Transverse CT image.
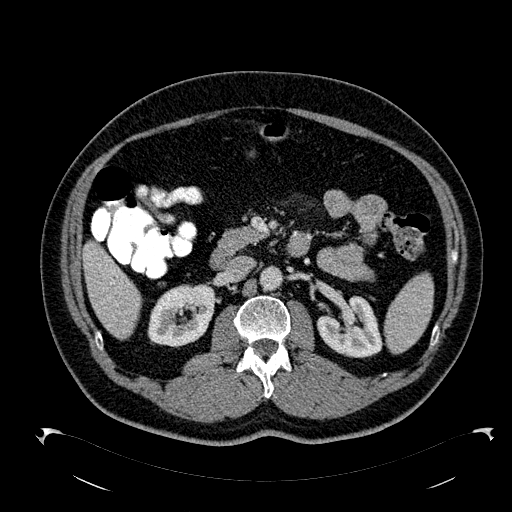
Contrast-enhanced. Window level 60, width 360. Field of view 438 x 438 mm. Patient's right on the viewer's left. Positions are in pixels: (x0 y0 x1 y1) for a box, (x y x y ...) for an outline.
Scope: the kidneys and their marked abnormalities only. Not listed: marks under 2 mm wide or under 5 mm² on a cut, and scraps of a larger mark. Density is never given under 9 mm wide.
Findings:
The right renal parenchyma is at (148 283 216 349). Left kidney (315 295 383 359); the slice crosses its interpolar region.
No focal abnormality is marked in either kidney on this image.